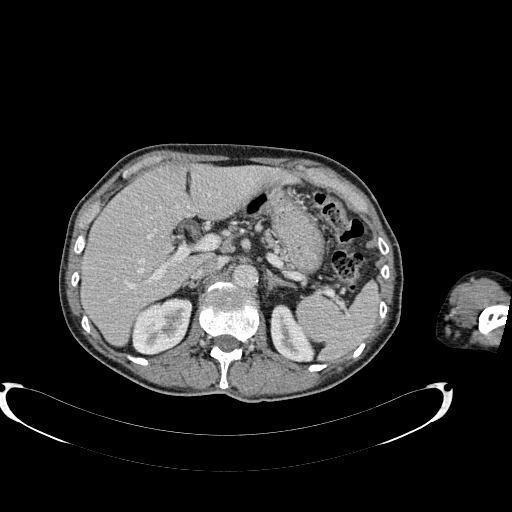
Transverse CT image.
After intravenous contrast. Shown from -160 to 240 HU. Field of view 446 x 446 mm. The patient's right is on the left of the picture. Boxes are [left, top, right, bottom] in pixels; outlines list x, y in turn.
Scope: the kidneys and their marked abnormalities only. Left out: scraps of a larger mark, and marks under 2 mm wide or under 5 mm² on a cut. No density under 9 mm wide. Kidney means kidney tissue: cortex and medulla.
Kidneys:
The right renal parenchyma is at [132, 297, 194, 357]; the slice crosses its upper third. The left renal parenchyma is at [268, 304, 316, 364], at the level of its upper third.
No focal lesion is recorded in either kidney on this cut.